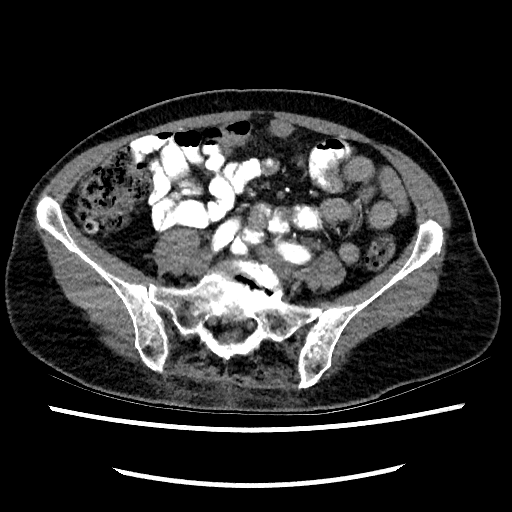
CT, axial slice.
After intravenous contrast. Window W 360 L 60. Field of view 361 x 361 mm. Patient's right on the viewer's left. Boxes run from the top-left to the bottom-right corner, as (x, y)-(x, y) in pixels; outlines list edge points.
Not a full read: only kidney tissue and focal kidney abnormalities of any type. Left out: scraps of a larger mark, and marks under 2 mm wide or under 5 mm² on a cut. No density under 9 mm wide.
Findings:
The slice lies below the level of the kidneys, by less than 3 cm; no kidney tissue is cut.